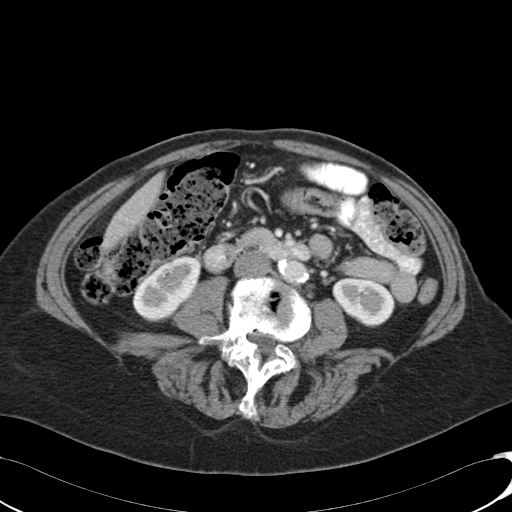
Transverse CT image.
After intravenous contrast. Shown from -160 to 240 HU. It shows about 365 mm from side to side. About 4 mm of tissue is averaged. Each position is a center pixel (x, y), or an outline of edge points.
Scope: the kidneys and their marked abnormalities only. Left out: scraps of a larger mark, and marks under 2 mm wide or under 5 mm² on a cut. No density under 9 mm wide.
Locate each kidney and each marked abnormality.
Right kidney tissue: outline (181, 257) (195, 258) (199, 262) (198, 282) (196, 283) (194, 292) (185, 302) (183, 302) (177, 308) (177, 310) (170, 317) (165, 318) (164, 320) (149, 321) (146, 318) (140, 316) (133, 306) (133, 299) (137, 286) (143, 281) (143, 279) (146, 276) (153, 274) (154, 272) (162, 268) (164, 265) (169, 264) (170, 262), cut through its lower third. Left kidney tissue: outline (341, 279) (370, 279) (371, 281) (380, 283) (384, 288) (389, 290) (390, 295) (393, 297) (394, 309) (391, 316) (384, 323) (379, 325) (366, 325) (361, 323) (357, 318) (349, 316) (335, 300) (334, 291) (332, 290) (334, 288) (335, 283), cut through its lower third.
Focal abnormality of the right kidney, at center (188, 271); smaller than 5 mm in this plane.
The left kidney shows no marked focal abnormality here.